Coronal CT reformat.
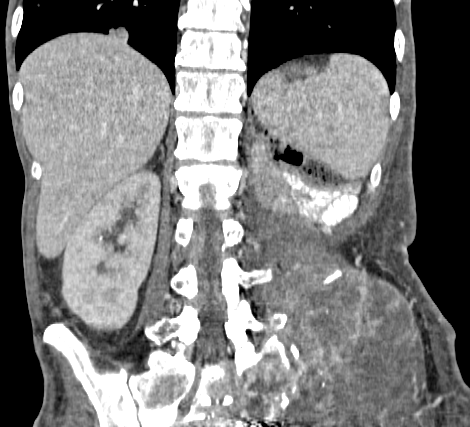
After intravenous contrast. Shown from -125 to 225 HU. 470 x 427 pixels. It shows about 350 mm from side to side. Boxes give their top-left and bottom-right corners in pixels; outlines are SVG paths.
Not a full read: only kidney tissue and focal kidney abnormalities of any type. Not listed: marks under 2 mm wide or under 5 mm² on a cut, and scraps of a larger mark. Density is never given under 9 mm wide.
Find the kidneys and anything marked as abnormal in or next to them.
Right kidney x1=60 y1=169 x2=162 y2=331. The left renal fossa holds no kidney.
No focal abnormality is marked in the right kidney on this image.